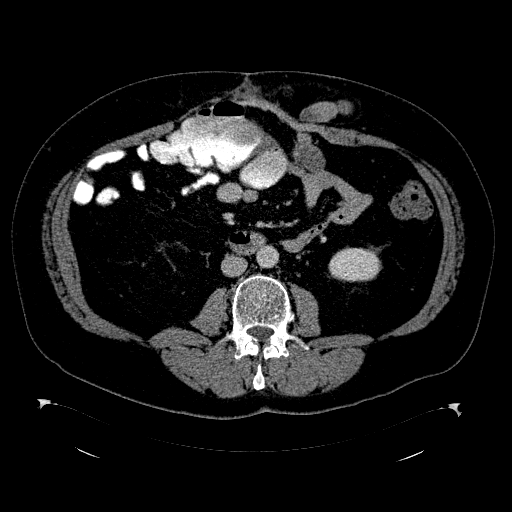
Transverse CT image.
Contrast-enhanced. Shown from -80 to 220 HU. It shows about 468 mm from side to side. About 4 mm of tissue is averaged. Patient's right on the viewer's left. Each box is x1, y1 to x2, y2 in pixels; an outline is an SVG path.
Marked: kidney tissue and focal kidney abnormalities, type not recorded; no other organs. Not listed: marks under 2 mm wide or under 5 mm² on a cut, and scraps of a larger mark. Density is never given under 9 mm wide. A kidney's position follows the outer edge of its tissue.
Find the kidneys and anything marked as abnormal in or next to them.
This cut lies at the very end of the right kidney. The left renal parenchyma is at x1=326 y1=246 x2=381 y2=284; the slice crosses its lower pole.
No focal abnormality is recorded in the left kidney on this cut.